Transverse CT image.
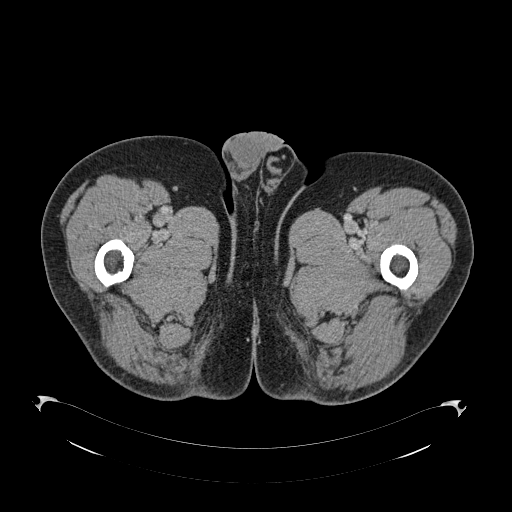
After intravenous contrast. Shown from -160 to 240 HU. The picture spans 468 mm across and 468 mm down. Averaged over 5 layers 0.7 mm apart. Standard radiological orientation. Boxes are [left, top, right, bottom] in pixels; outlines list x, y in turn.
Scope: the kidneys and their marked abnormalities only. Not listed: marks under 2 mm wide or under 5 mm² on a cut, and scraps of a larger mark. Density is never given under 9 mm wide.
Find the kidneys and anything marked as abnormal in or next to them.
The slice lies below the level of the kidneys, by roughly 31 cm; no kidney tissue is cut.